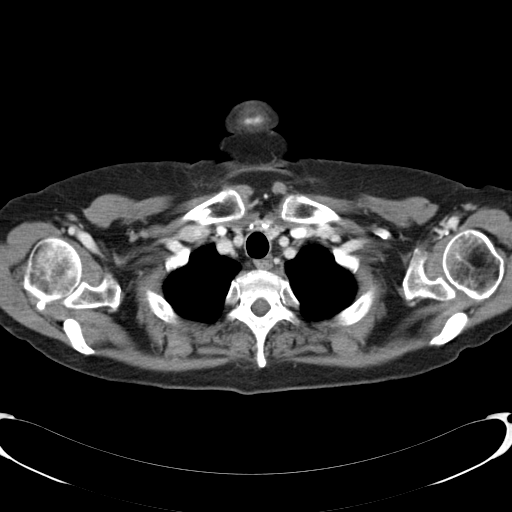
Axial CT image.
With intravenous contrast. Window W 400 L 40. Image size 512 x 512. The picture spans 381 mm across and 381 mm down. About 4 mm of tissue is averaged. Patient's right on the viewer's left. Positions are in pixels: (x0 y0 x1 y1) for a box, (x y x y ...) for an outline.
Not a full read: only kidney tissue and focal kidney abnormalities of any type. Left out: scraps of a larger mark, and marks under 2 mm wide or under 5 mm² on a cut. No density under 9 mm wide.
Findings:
The slice lies above the level of the kidney, by about 25 cm; no kidney tissue is cut.